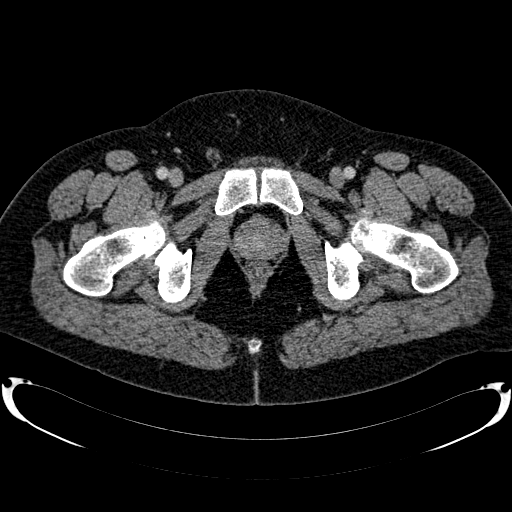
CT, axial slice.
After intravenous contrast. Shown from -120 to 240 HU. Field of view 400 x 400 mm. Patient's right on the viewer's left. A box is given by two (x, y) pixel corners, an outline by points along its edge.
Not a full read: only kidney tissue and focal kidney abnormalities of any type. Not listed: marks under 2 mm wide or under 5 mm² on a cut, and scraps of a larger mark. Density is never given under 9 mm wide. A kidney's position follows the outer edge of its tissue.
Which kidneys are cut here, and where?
The slice lies below the level of the kidneys, by about 21 cm; no kidney tissue is cut.
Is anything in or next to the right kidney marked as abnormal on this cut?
No.
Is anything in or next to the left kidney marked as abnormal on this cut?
No.